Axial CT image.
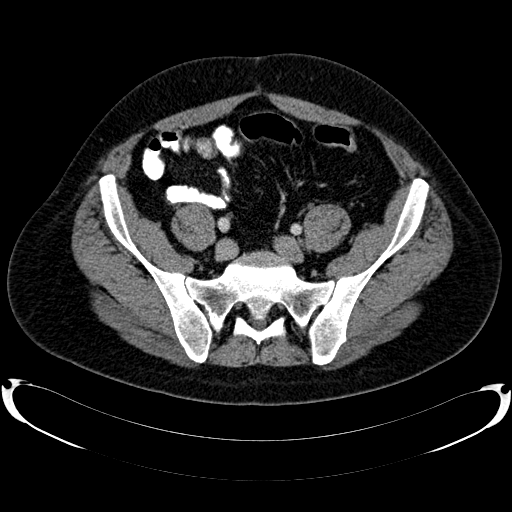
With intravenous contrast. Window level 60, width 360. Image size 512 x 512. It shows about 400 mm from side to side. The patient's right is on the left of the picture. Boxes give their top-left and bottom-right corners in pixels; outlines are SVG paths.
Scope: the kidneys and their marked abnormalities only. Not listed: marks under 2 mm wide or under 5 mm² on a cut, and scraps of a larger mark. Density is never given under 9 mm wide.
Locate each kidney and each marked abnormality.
This slice is roughly 9 cm below the level of the kidneys and shows no kidney.